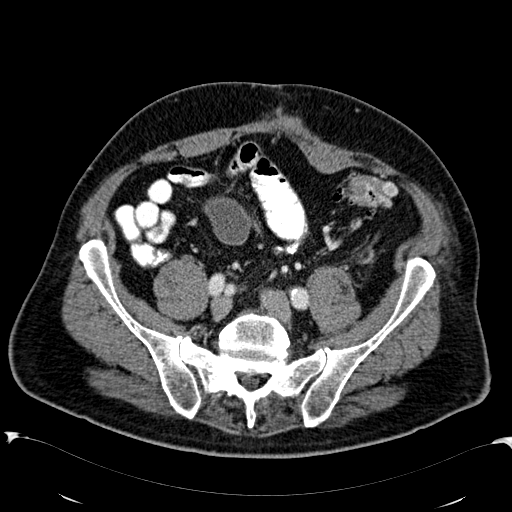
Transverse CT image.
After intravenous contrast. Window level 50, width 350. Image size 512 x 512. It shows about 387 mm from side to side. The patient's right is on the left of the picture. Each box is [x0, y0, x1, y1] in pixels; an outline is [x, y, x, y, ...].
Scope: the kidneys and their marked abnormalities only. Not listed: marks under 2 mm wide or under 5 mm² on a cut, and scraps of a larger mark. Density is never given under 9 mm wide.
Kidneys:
This slice is about 8 cm below the level of the kidneys and shows no kidney.